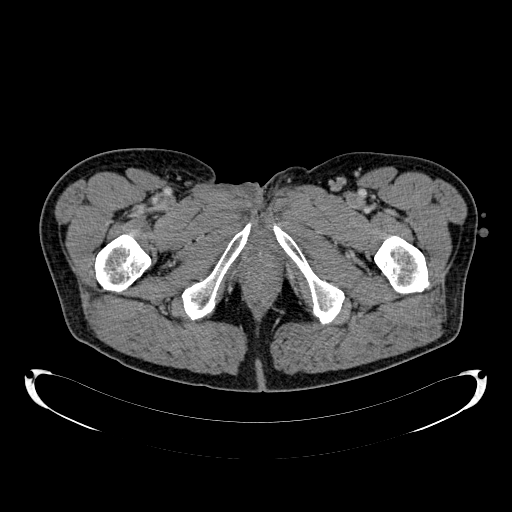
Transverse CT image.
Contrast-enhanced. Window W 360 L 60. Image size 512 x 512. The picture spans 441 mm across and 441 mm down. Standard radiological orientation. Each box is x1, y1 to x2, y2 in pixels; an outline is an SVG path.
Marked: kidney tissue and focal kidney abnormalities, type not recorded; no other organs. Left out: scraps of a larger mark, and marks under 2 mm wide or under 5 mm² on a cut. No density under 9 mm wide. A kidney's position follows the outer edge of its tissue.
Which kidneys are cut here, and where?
This slice is roughly 20 cm below the level of the kidneys and shows no kidney.
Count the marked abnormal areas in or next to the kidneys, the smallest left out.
None.